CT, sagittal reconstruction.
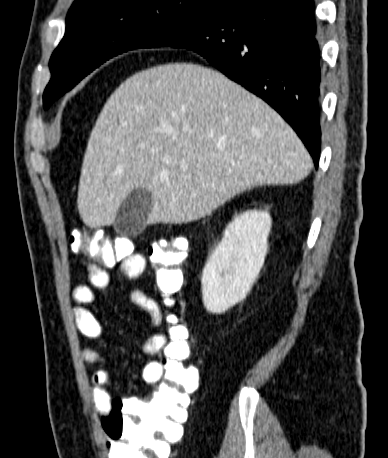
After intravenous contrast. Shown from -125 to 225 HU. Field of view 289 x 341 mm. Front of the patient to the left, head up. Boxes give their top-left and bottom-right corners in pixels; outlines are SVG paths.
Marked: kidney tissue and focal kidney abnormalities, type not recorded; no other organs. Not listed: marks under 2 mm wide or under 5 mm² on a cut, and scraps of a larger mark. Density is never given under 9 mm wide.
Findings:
Right kidney tissue: outline M253 212L257 214H261L266 212L271 222L268 246L263 266L255 280L252 282L250 290L242 300L236 302L226 310H208L204 306L205 303L203 292V274L205 264L216 244H218L221 241V238L228 226L232 222L237 220L240 216H244Z.
The right kidney shows no marked lesion here.